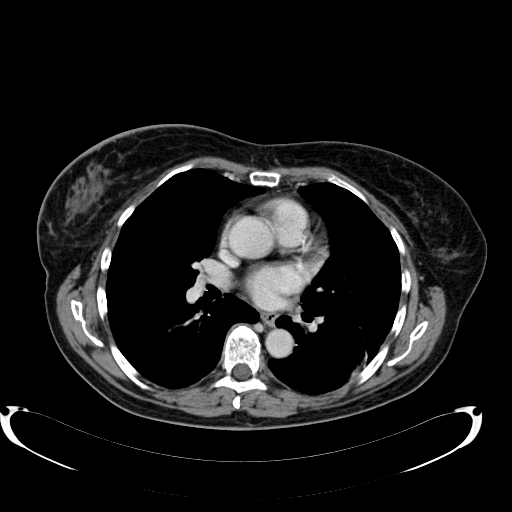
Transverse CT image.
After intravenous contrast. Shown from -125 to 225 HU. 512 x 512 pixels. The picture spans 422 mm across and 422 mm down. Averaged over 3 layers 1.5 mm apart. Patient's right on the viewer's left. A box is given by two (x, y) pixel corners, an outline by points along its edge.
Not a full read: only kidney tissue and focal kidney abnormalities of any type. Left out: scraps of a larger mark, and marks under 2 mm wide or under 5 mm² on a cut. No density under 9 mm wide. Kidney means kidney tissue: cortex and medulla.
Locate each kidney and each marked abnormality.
This slice is about 11 cm above the level of the kidneys and shows no kidney.